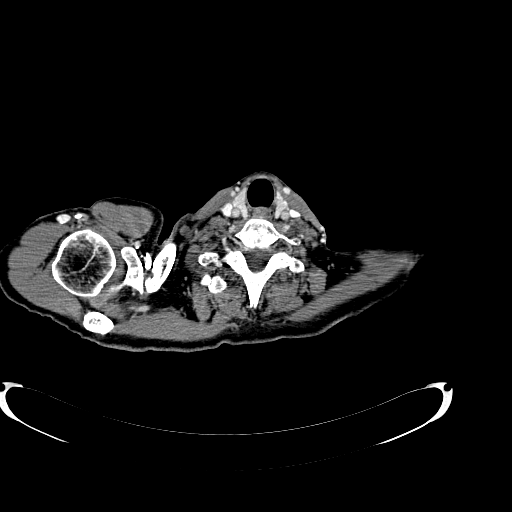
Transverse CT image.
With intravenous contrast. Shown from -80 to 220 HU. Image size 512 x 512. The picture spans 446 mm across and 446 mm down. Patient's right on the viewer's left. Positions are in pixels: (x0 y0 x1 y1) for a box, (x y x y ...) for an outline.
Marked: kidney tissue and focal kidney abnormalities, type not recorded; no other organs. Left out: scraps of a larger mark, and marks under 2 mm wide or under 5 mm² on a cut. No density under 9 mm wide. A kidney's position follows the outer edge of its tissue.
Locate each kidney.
The slice lies above the level of the kidneys, by about 30 cm; no kidney tissue is cut.
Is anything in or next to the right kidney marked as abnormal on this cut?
No.
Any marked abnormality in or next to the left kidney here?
No.